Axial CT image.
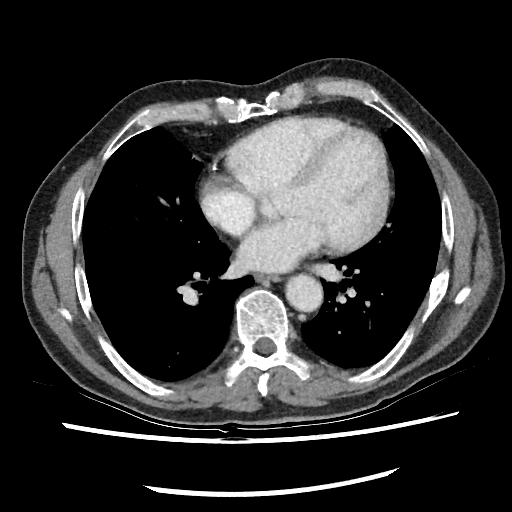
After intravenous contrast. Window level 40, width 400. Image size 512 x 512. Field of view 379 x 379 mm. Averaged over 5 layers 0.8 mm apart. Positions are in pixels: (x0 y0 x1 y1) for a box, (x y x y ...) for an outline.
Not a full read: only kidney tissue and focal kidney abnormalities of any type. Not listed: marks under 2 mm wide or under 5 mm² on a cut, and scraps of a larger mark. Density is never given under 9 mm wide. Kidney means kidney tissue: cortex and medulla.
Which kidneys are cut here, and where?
The slice lies above the level of the kidneys, by roughly 12 cm; no kidney tissue is cut.
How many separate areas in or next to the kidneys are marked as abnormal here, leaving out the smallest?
None.